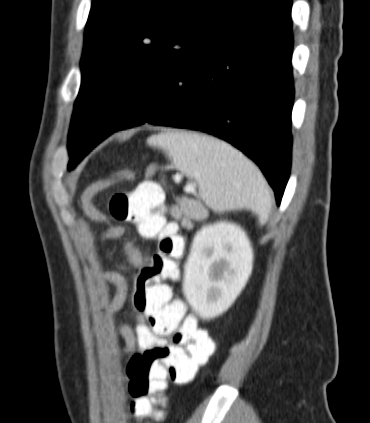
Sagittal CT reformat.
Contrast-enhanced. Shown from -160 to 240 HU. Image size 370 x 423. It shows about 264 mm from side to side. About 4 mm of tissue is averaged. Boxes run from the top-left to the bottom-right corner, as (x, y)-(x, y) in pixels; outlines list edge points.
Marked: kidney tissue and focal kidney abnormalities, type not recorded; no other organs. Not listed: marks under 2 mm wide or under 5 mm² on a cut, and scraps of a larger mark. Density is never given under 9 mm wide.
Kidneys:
The left renal parenchyma is at (181, 219)-(255, 322).
No focal abnormality is marked in the left kidney on this image.